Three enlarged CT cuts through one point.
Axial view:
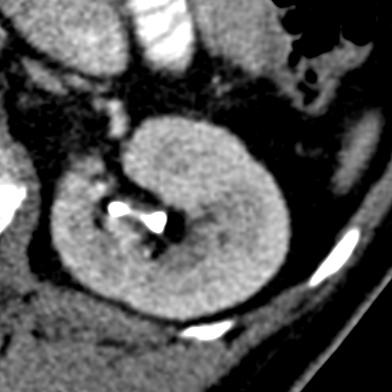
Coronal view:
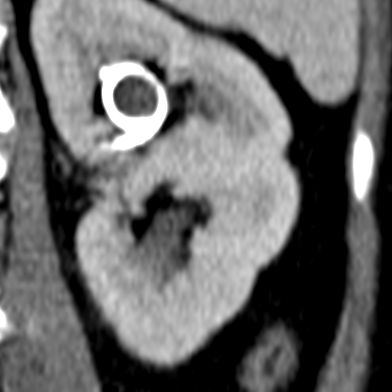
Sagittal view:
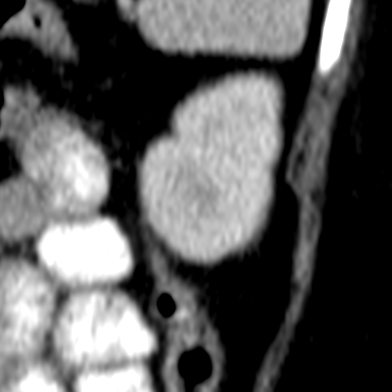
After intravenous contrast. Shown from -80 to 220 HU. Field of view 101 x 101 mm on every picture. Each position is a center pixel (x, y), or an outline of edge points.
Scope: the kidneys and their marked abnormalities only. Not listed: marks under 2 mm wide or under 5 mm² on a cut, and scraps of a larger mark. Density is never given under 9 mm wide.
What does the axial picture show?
Left kidney tissue: outline (153, 120) (199, 120) (226, 130) (230, 137) (239, 140) (246, 153) (252, 156) (265, 169) (265, 172) (274, 178) (281, 195) (281, 201) (287, 204) (287, 213) (290, 216) (290, 247) (287, 256) (281, 259) (281, 265) (274, 279) (255, 292) (251, 298) (226, 308) (220, 308) (216, 314) (172, 321) (168, 318) (142, 314) (139, 308) (133, 308) (126, 302) (104, 298) (100, 292) (88, 289) (77, 275) (65, 266) (58, 246) (52, 243) (52, 231) (49, 228) (49, 201) (62, 181) (67, 179) (66, 175) (83, 174) (93, 182) (93, 226) (105, 238) (134, 254) (149, 257) (152, 260) (177, 260) (187, 257) (198, 249) (201, 239) (198, 216) (197, 214) (194, 219) (190, 219) (187, 211) (185, 215) (180, 215) (182, 212) (174, 209) (168, 200) (151, 193) (145, 184) (139, 184) (125, 170) (125, 150) (132, 134) (142, 124).
No focal abnormality is marked in the left kidney on this image.
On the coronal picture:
Left kidney tissue: outline (39, 0) (138, 0) (150, 4) (162, 14) (168, 15) (178, 26) (185, 27) (203, 38) (220, 39) (230, 49) (237, 50) (246, 60) (254, 63) (288, 115) (290, 122) (288, 157) (300, 195) (300, 205) (290, 236) (272, 263) (262, 268) (252, 293) (243, 303) (241, 310) (224, 326) (220, 333) (211, 336) (205, 345) (190, 357) (170, 367) (159, 366) (137, 357) (130, 348) (120, 341) (115, 331) (105, 321) (93, 294) (85, 283) (78, 257) (77, 235) (81, 220) (90, 208) (100, 201) (119, 201) (122, 204) (123, 215) (127, 220) (126, 227) (132, 239) (147, 254) (159, 260) (178, 265) (188, 253) (194, 232) (204, 222) (207, 211) (198, 197) (184, 190) (163, 184) (142, 186) (116, 183) (114, 182) (116, 178) (127, 177) (129, 175) (118, 172) (110, 166) (92, 164) (73, 145) (65, 141) (60, 128) (50, 118) (51, 110) (39, 64) (32, 51) (32, 14).
The left kidney shows no marked focal abnormality here.
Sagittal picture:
Left kidney tissue: outline (238, 74) (263, 74) (282, 89) (282, 151) (278, 169) (273, 175) (272, 199) (266, 221) (249, 246) (214, 265) (195, 265) (176, 253) (147, 224) (143, 216) (140, 194) (140, 167) (146, 151) (153, 147) (174, 123) (175, 115) (182, 103) (188, 101) (204, 87) (222, 84).
The left kidney shows no marked focal abnormality here.